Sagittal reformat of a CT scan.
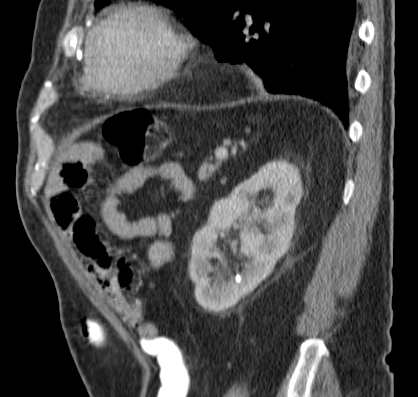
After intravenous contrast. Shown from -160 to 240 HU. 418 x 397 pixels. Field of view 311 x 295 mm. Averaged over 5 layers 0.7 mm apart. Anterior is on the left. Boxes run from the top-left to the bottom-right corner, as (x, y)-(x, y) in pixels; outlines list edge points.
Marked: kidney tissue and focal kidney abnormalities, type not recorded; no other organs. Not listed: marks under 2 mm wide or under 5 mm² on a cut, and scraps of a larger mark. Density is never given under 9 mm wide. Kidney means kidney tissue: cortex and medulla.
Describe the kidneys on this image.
Left kidney tissue: (187, 157)-(306, 314).